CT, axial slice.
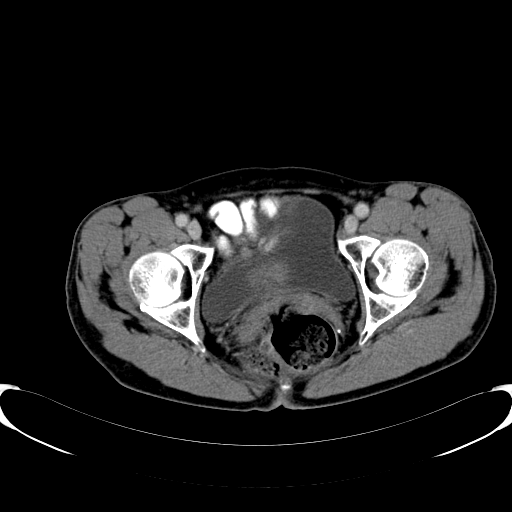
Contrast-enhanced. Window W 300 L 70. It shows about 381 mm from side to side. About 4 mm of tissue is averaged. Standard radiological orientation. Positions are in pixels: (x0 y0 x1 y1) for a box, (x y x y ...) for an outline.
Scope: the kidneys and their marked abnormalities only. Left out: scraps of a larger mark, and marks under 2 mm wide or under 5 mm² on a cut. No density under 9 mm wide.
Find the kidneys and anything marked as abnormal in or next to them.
No kidney is on this slice, which lies roughly 13 cm below the level of the kidneys.